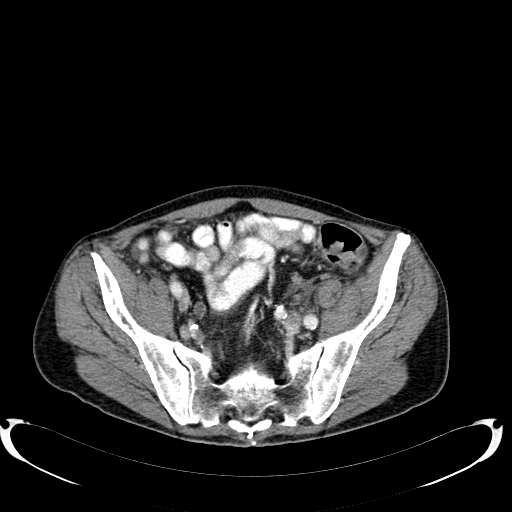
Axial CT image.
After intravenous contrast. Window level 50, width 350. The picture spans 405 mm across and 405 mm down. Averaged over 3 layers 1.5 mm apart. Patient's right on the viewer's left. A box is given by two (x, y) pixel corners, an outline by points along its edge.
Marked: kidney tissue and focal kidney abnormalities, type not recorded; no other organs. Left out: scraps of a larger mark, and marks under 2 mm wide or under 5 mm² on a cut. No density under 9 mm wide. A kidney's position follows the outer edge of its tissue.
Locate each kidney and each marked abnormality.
This slice is roughly 8 cm below the level of the kidney and shows no kidney.